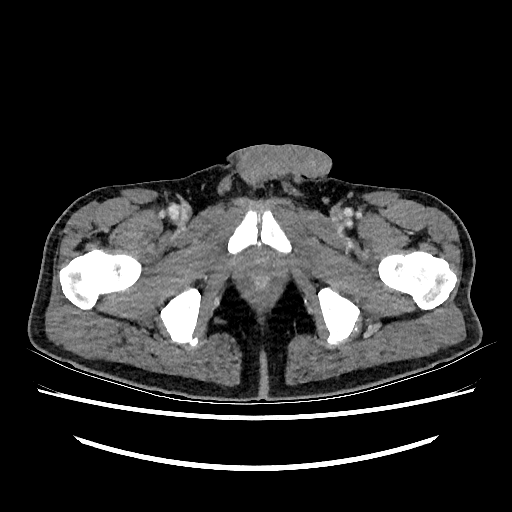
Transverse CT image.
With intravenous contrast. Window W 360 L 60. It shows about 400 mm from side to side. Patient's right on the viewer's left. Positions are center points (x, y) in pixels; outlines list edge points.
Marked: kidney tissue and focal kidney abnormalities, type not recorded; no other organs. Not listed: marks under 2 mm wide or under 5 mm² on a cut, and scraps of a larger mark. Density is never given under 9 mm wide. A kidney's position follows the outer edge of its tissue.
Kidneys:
This slice is about 20 cm below the level of the kidneys and shows no kidney.